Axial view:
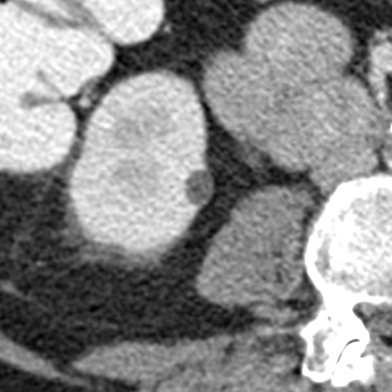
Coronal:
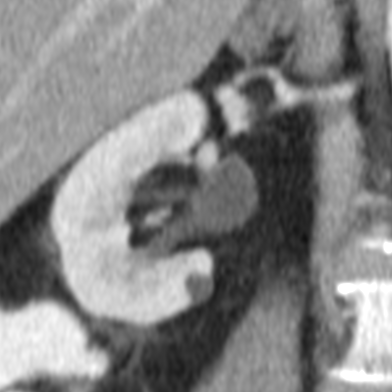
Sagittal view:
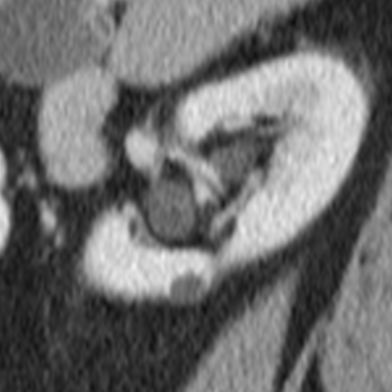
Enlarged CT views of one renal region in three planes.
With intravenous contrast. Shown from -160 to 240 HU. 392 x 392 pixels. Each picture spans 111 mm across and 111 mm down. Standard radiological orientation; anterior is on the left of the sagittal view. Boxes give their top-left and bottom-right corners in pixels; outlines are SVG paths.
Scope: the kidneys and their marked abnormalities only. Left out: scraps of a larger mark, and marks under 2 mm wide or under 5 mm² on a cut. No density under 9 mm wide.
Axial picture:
The right renal parenchyma is at x1=70 y1=69 x2=209 y2=258.
11 mm focal lesion of the right kidney, medial part, at x1=183 y1=168 x2=216 y2=210.
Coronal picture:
Right kidney tissue: outline M182 91H190L200 98L203 114L199 132L184 153L176 158L164 159L137 183L127 203V240L129 249L139 265L153 263L168 253H186L194 248H200L211 259L213 278L210 279L196 272L191 274L186 281L190 304L158 326L120 327L103 317L85 311L82 298L67 283L63 257L59 252L53 230L52 212L54 203L59 191L79 161L98 144L101 138L146 106L155 103L166 95Z.
The right kidney has a focal lesion of 10 mm, medial part, at x1=183 y1=269 x2=215 y2=308.
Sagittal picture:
Right kidney tissue: in two parts, outline M113 211H118L125 216L133 234L142 241L160 243L166 248H188L198 253L212 255L223 272L208 284L199 275L193 273L190 272L181 275L172 284V299H168L160 291L146 294H126L111 290L96 278L92 269L90 252L96 227L105 216Z and outline M300 41L313 42L334 54L355 76L360 85L365 97V119L357 150L343 182L327 205L292 240L282 244L274 251L240 254L231 258L225 252L226 245L234 238L237 220L247 196L255 183L267 175L274 160L276 146L282 136V131L271 116H258L251 124L246 126H216L202 135L194 136L185 129L180 109L186 98L200 87L222 81L234 75L249 73L264 63L274 62L284 53L291 51L296 43Z.
11 mm focal lesion of the right kidney, at x1=169 y1=269 x2=208 y2=308.
Axial x1=183 y1=168 x2=216 y2=210, coronal x1=183 y1=269 x2=215 y2=308 and sagittal x1=169 y1=269 x2=208 y2=308 show the same focal lesion: right kidney, transverse 8 mm, AP 11 mm, craniocaudal 10 mm.